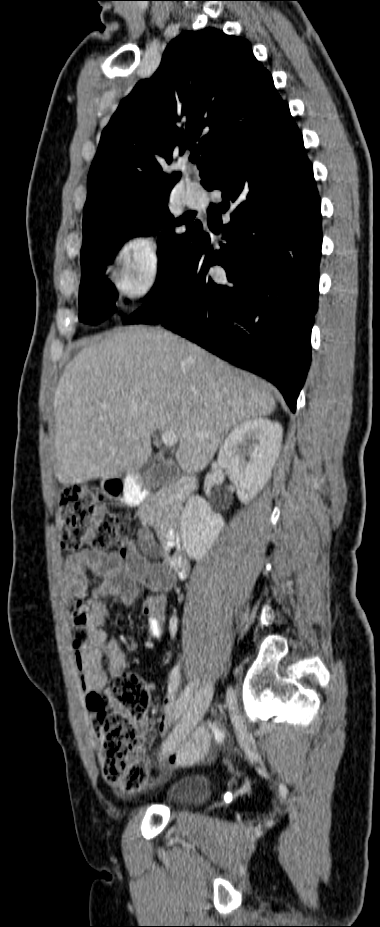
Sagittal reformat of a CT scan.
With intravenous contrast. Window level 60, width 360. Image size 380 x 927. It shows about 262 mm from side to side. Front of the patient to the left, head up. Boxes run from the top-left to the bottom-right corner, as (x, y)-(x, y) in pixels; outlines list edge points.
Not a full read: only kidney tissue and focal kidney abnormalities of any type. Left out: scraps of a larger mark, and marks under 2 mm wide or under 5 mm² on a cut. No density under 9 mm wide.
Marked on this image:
Right kidney tissue: in two parts, outline (192, 496) (198, 496) (205, 500) (215, 513) (220, 514) (222, 520) (221, 530) (213, 539) (211, 546) (202, 559) (193, 559) (188, 553) (185, 552) (186, 549) (182, 542) (181, 520) (187, 503) and outline (252, 418) (267, 418) (273, 422) (278, 422) (281, 426) (283, 435) (279, 447) (280, 452) (275, 460) (274, 467) (265, 480) (264, 485) (245, 503) (238, 496) (236, 488) (230, 481) (230, 476) (226, 472) (226, 469) (219, 464) (219, 454) (232, 431) (243, 422) (247, 422).
The right kidney shows no marked focal lesion here.